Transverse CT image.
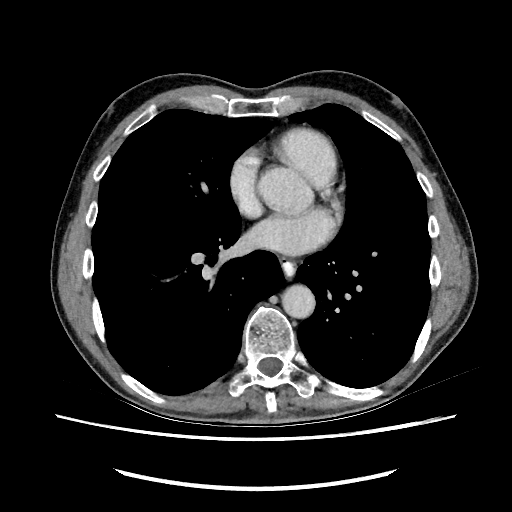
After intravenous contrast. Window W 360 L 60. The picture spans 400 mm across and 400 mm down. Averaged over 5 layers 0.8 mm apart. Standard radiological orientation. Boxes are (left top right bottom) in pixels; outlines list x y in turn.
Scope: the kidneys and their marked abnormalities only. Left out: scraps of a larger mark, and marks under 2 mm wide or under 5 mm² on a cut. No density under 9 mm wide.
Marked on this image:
This slice is roughly 10 cm above the level of the kidneys and shows no kidney.